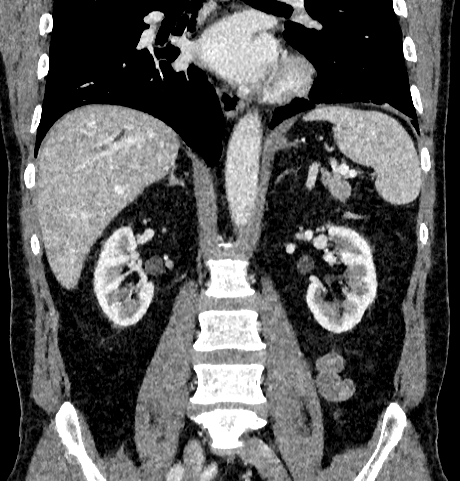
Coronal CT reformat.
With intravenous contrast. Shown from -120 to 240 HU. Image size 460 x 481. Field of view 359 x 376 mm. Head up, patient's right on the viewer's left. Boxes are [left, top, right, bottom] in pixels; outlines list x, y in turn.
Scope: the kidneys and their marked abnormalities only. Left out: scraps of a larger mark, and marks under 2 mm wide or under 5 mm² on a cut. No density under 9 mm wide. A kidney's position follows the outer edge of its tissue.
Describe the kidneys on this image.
Right kidney tissue: [92, 225, 156, 330]. Left kidney tissue: [304, 223, 379, 337].
No focal abnormality is marked in the left kidney on this image.